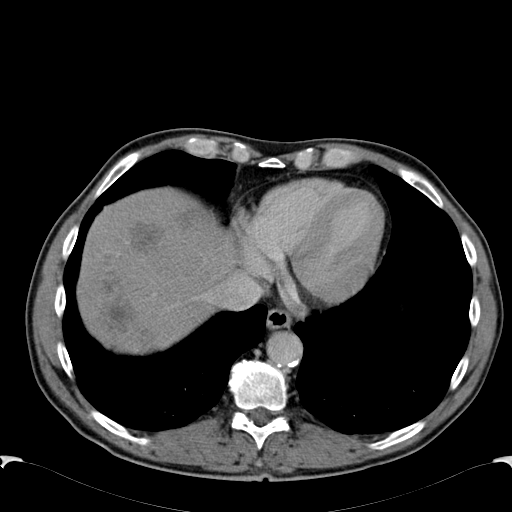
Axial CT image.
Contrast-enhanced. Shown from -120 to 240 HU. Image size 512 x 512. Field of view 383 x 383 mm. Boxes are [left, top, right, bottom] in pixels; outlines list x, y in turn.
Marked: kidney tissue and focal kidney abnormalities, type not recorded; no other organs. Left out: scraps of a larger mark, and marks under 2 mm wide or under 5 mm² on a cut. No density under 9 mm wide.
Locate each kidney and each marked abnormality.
This slice is roughly 4 cm above the level of the kidneys and shows no kidney.